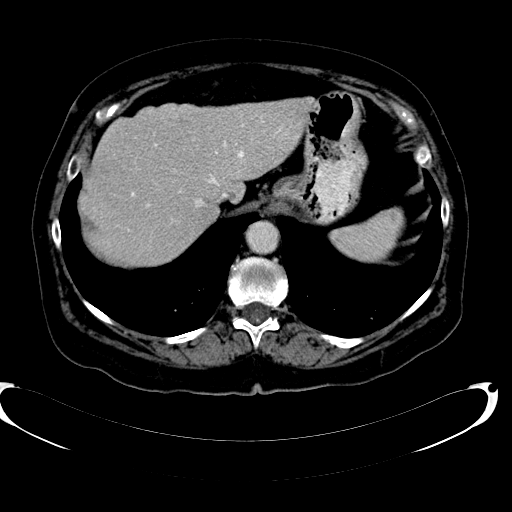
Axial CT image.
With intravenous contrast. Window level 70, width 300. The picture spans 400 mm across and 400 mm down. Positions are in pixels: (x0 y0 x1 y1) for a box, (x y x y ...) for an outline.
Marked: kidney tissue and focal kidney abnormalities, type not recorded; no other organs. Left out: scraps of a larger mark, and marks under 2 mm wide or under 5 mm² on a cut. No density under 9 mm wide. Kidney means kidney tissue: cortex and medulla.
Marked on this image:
No kidney is on this slice, which lies about 3 cm above the level of the kidneys.